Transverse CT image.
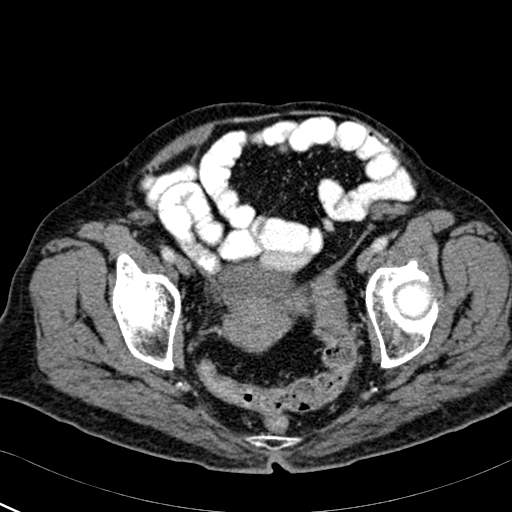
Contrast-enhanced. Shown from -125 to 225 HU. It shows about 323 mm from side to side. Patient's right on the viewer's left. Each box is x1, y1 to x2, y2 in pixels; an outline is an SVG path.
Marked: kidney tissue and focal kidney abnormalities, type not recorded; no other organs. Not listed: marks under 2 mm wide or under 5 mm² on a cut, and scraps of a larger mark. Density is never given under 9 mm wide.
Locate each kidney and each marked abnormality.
This slice is roughly 14 cm below the level of the kidneys and shows no kidney.